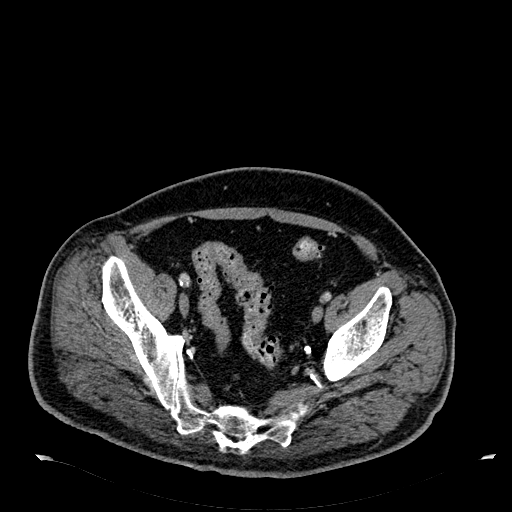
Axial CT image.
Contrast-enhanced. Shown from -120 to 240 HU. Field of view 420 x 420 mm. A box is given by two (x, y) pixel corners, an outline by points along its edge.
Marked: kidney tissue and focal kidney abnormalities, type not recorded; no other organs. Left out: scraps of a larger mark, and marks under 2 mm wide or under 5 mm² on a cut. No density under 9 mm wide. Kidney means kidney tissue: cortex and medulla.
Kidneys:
No kidney is on this slice, which lies about 14 cm below the level of the kidneys.